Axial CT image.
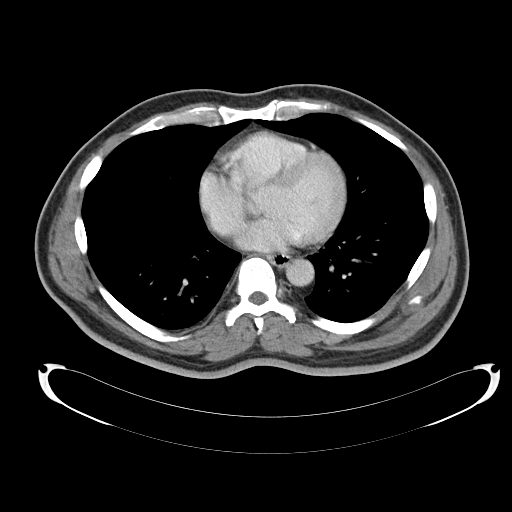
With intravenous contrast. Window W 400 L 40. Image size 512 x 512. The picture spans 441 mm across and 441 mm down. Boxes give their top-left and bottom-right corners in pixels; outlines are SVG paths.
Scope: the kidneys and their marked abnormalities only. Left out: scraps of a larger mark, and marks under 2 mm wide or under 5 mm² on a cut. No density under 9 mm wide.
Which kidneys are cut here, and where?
No kidney is on this slice, which lies about 9 cm above the level of the kidneys.
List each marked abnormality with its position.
None.